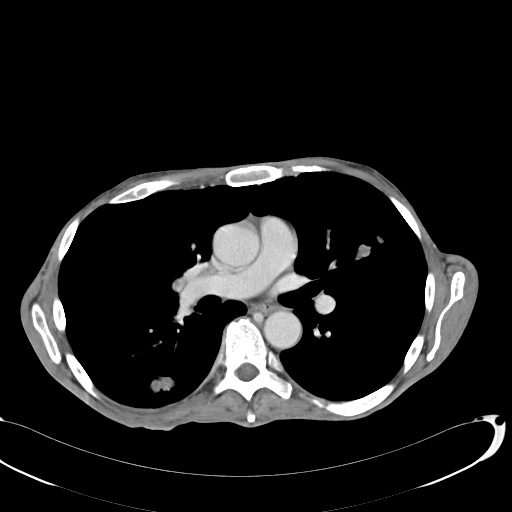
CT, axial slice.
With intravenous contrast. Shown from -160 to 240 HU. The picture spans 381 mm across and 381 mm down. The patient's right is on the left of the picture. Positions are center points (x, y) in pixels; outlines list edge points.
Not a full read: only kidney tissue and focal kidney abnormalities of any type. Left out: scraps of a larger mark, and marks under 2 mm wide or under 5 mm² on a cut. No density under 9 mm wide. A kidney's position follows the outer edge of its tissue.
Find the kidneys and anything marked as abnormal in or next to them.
The slice lies above the level of the kidney, by roughly 20 cm; no kidney tissue is cut.